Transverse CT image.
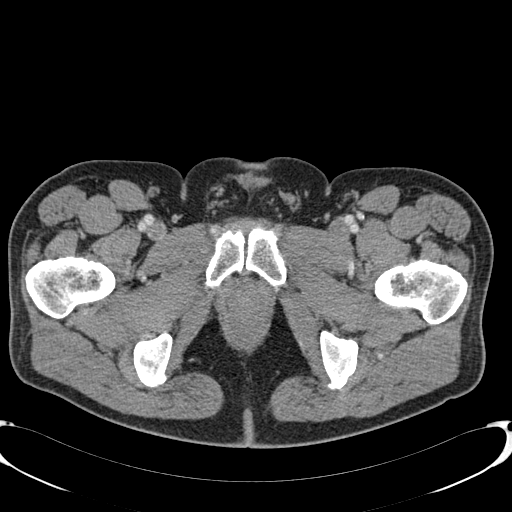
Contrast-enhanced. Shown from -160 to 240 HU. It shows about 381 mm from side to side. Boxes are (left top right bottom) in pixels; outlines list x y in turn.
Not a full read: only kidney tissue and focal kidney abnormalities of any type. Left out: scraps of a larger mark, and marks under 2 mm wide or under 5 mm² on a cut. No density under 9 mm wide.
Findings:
The slice lies below the level of the kidneys, by roughly 24 cm; no kidney tissue is cut.